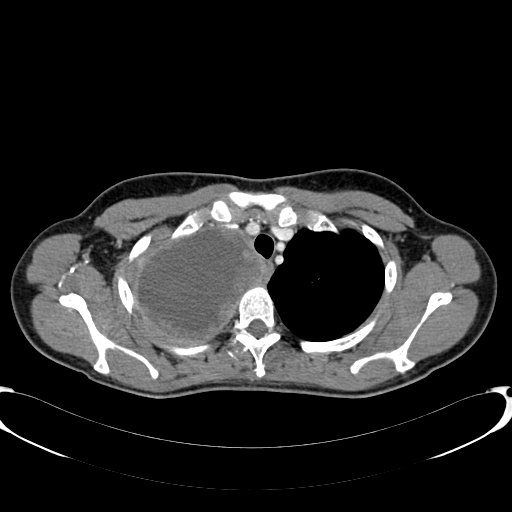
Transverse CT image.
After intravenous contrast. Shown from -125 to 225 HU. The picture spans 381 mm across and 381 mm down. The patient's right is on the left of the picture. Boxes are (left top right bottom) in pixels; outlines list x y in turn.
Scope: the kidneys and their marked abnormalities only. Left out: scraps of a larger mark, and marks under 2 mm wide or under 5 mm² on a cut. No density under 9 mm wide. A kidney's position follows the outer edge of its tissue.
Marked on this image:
This slice is about 21 cm above the level of the kidneys and shows no kidney.